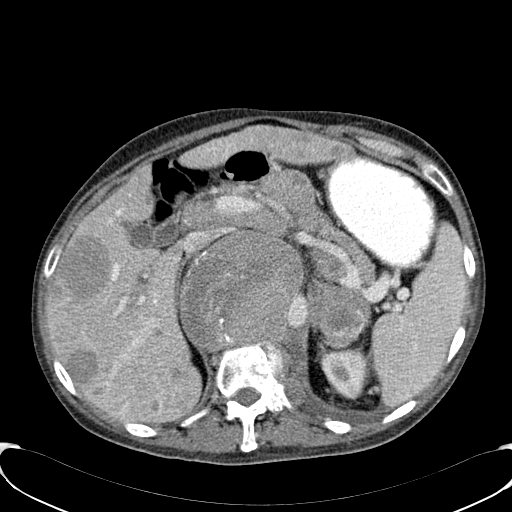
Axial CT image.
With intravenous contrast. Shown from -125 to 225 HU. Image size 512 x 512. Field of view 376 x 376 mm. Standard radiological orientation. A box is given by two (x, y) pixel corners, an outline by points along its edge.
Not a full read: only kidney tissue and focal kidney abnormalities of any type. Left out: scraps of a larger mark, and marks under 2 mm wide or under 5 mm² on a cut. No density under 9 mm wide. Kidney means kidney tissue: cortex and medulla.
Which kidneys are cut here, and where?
No right kidney on this image. Left kidney (321, 350)-(367, 400), at the level of its upper pole.
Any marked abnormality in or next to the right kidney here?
No.
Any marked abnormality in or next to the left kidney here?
No. The left kidney shows no marked focal lesion here.